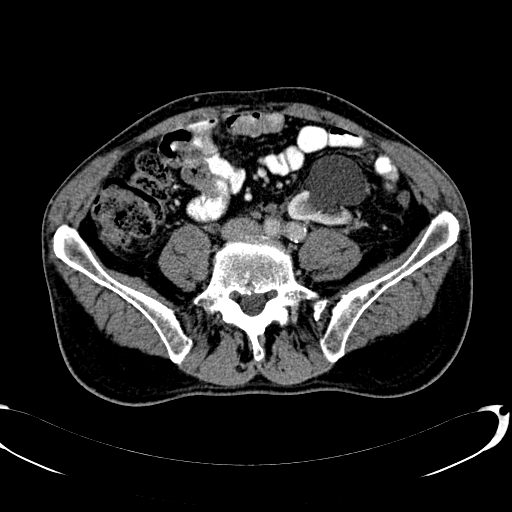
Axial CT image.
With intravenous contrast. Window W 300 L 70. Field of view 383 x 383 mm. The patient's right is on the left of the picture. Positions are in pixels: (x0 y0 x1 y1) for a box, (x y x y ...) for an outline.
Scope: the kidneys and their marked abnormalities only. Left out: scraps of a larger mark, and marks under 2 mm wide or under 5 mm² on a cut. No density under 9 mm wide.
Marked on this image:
The right kidney is not seen on this cut. The left renal parenchyma is at (287 189 355 229); the slice crosses its lower pole.